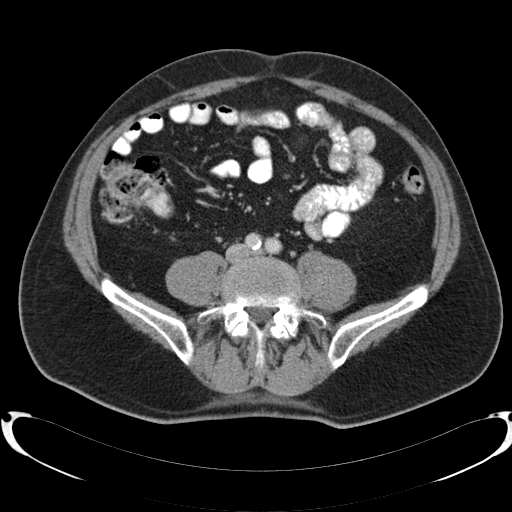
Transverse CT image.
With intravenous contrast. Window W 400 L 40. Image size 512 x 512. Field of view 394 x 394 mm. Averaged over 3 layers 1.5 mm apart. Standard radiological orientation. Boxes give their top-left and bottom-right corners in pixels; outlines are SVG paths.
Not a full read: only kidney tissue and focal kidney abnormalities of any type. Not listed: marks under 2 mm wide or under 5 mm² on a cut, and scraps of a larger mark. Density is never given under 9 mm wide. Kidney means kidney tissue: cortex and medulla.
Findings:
The slice lies below the level of the kidneys, by roughly 4 cm; no kidney tissue is cut.